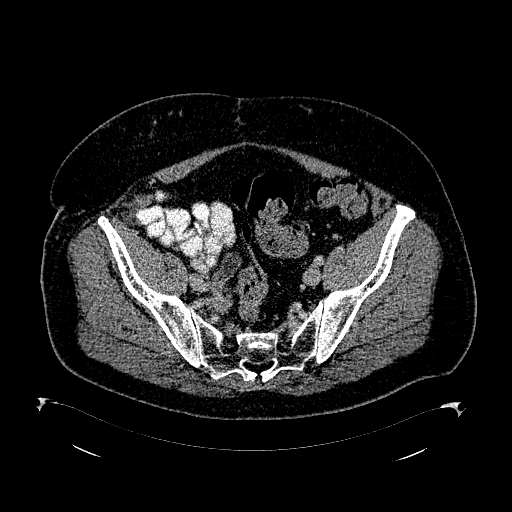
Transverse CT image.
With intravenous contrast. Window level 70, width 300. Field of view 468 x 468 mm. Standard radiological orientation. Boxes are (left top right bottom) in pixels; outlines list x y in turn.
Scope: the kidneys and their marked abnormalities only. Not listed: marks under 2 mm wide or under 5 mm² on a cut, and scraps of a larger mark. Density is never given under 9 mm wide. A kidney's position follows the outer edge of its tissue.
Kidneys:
This slice is about 14 cm below the level of the kidneys and shows no kidney.